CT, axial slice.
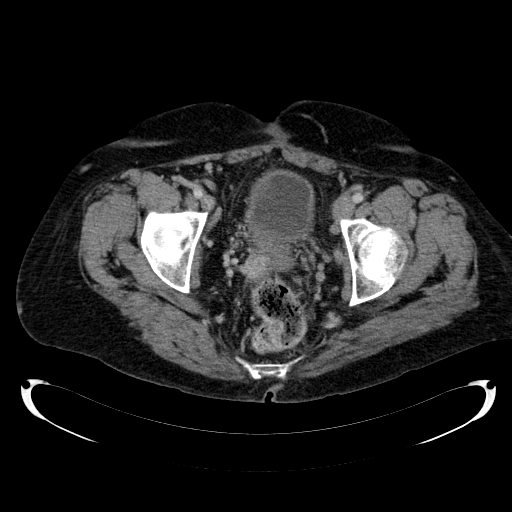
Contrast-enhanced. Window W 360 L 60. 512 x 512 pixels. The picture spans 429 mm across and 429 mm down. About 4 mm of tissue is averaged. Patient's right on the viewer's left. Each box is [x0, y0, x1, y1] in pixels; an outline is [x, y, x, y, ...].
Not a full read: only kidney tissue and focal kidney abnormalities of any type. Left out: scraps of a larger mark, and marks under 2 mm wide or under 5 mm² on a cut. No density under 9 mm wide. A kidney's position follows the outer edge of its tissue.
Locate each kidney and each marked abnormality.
The slice lies below the level of the kidney, by roughly 15 cm; no kidney tissue is cut.